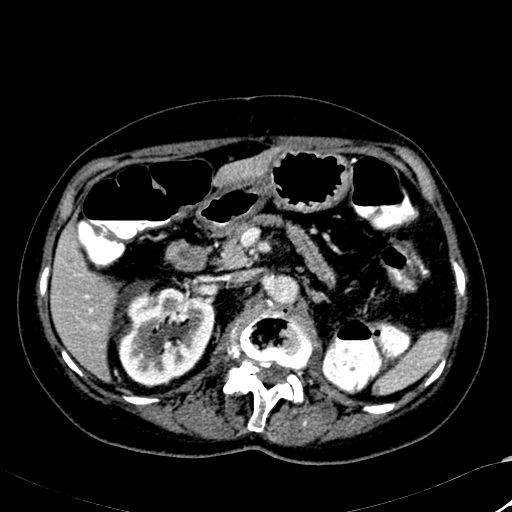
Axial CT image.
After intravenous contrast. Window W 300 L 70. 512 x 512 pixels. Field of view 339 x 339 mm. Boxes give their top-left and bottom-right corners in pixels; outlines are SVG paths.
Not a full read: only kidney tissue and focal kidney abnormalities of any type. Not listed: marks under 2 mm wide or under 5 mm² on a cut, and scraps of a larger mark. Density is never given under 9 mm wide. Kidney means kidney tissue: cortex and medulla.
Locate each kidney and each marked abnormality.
Right kidney tissue: outline M161 290L180 291L181 294L187 300H199L206 302L212 308L214 323L211 337L205 351L196 365L190 371L180 377L167 381V383L157 385H145L139 383L129 375L123 367L119 353V342L121 338L126 335L134 326V321L129 316V306L131 302L144 295H159L163 292Z. There is no left kidney.
The right kidney shows no marked abnormality here.